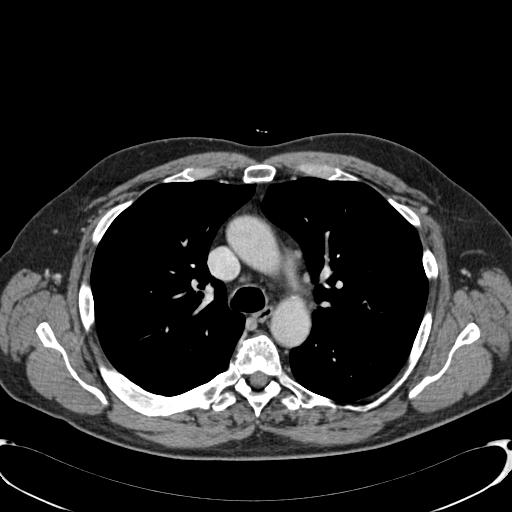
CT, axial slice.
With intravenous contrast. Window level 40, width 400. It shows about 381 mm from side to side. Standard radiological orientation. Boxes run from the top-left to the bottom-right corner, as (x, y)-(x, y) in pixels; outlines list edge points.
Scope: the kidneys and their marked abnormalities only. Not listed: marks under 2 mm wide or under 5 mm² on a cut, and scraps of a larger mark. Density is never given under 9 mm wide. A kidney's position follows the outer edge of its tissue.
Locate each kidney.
This slice is roughly 20 cm above the level of the kidneys and shows no kidney.
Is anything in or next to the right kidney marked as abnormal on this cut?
No.
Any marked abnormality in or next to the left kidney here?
No.